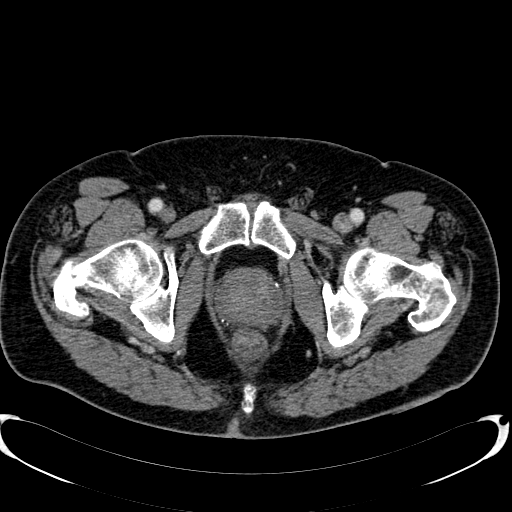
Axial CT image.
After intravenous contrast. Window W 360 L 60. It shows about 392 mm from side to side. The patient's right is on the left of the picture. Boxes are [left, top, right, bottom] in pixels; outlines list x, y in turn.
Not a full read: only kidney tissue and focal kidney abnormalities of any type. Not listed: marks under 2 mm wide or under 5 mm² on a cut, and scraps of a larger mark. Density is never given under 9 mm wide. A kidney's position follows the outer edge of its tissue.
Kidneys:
This slice is about 16 cm below the level of the kidneys and shows no kidney.